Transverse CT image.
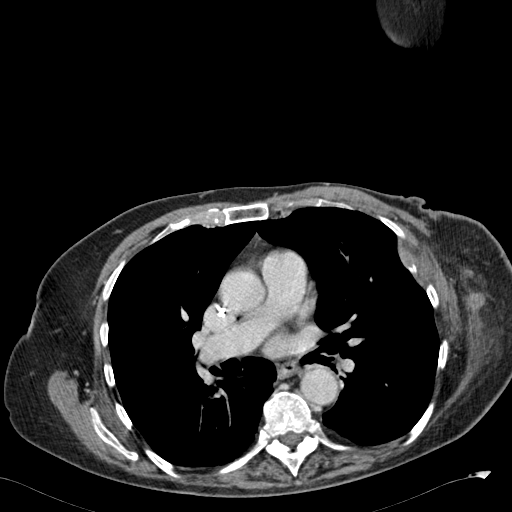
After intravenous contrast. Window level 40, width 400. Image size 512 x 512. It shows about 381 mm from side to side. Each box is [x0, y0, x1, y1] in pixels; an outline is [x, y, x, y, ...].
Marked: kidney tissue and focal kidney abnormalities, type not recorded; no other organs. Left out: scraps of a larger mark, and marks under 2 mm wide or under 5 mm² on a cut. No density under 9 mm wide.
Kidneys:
This slice is roughly 10 cm above the level of the kidneys and shows no kidney.